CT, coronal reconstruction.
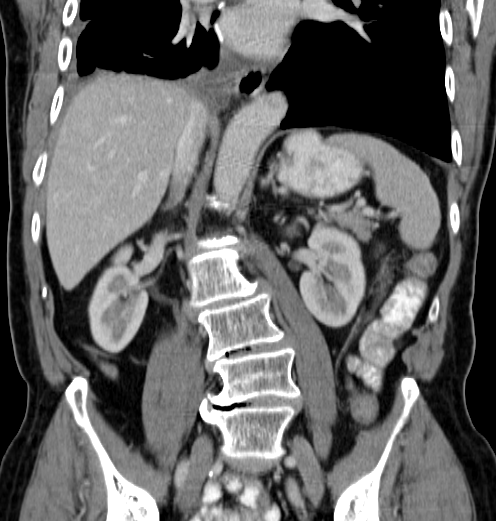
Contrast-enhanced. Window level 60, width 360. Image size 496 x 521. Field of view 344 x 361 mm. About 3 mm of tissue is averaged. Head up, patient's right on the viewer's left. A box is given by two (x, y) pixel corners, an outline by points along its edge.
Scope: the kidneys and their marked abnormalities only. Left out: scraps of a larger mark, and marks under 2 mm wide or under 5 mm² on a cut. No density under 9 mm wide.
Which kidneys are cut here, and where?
The right renal parenchyma is at (86, 246)-(150, 355). The left renal parenchyma is at (298, 226)-(367, 331).
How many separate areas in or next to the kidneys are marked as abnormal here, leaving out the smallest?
None.
No focal abnormality is marked in either kidney on this image.